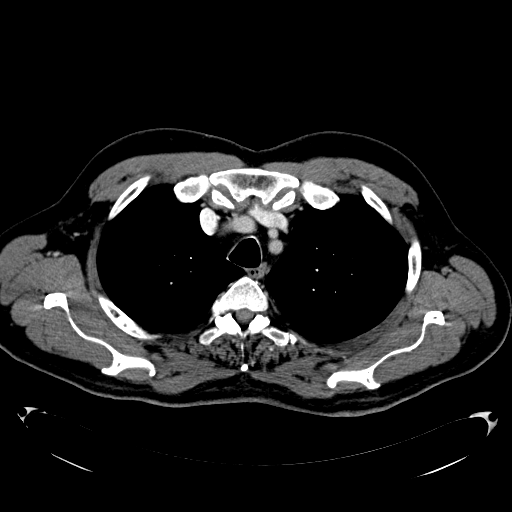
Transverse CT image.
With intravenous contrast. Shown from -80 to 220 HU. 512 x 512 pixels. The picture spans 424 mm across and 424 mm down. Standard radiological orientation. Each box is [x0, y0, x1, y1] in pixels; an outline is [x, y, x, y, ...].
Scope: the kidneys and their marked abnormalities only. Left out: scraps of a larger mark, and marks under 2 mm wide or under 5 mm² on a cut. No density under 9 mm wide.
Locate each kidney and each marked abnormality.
The slice lies above the level of the kidney, by about 23 cm; no kidney tissue is cut.